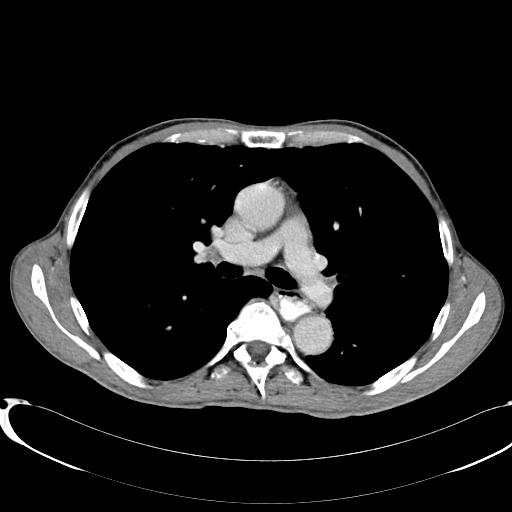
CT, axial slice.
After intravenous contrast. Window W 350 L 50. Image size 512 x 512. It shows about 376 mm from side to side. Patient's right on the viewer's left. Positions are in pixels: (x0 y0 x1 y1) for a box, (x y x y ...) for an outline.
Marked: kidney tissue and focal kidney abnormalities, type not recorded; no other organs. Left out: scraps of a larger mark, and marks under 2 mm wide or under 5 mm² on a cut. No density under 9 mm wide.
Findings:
This slice is roughly 14 cm above the level of the kidneys and shows no kidney.